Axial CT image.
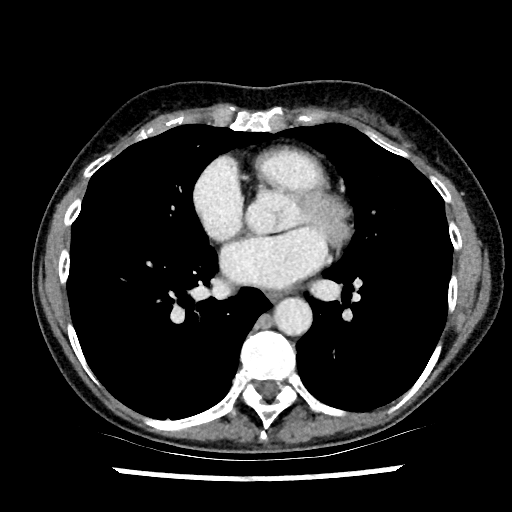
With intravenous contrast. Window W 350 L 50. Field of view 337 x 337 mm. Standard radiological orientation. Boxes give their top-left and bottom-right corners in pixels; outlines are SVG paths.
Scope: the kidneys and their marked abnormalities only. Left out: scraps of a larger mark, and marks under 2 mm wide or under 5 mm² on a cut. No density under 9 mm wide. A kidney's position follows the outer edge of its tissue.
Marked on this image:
The slice lies above the level of the kidneys, by about 10 cm; no kidney tissue is cut.